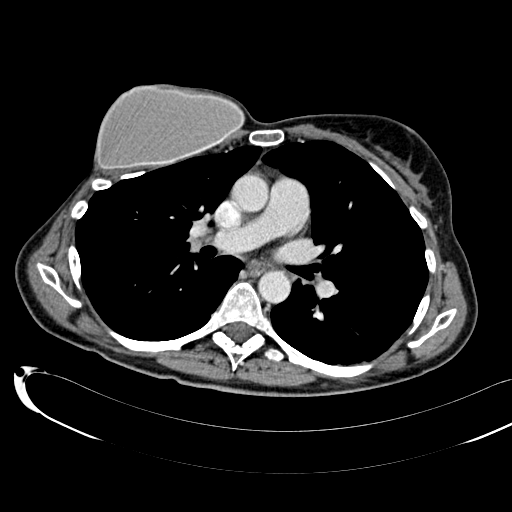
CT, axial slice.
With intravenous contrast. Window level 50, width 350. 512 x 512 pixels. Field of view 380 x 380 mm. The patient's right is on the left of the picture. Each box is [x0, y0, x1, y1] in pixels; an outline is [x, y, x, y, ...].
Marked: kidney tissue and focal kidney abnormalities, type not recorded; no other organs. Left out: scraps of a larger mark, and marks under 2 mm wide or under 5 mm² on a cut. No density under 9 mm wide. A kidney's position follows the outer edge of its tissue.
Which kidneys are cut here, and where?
No kidney is on this slice, which lies roughly 12 cm above the level of the kidneys.
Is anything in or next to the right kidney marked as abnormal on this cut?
No.
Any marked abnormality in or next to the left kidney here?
No.